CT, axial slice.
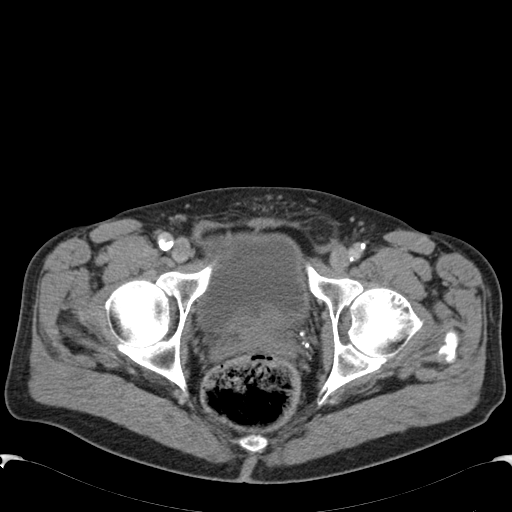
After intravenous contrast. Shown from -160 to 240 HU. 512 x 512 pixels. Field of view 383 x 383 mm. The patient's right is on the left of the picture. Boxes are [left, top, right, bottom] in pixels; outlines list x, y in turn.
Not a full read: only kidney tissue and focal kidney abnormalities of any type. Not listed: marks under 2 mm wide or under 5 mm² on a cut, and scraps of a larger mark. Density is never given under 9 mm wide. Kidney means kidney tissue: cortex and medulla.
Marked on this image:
The slice lies below the level of the kidneys, by roughly 17 cm; no kidney tissue is cut.